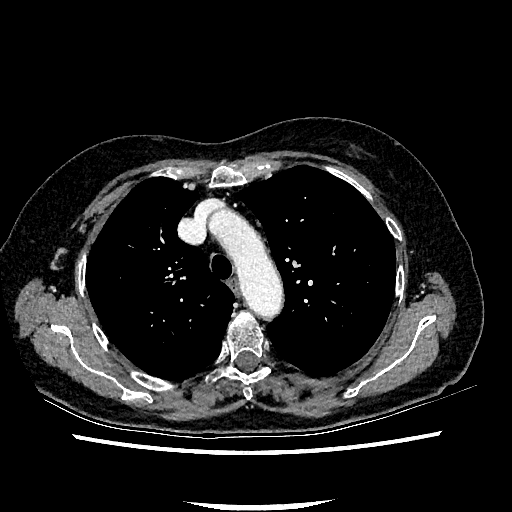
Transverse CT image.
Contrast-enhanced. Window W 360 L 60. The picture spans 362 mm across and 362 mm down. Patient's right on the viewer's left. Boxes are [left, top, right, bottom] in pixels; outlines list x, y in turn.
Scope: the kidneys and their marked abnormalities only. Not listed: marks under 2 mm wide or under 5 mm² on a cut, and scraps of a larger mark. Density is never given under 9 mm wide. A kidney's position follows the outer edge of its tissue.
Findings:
The slice lies above the level of the kidneys, by roughly 19 cm; no kidney tissue is cut.